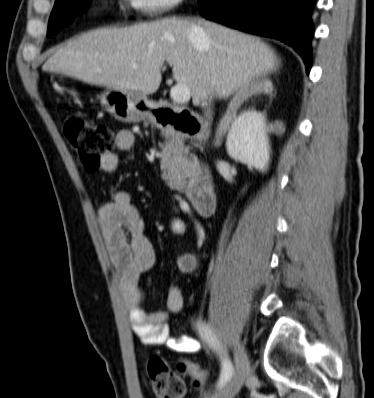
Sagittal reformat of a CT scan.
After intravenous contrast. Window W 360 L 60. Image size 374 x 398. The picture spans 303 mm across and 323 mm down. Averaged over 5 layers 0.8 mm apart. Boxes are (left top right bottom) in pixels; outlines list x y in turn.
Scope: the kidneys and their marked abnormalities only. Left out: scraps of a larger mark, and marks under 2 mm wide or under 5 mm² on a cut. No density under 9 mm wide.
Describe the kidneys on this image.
Right kidney (225 109 271 172).
No focal abnormality is marked in the right kidney on this image.